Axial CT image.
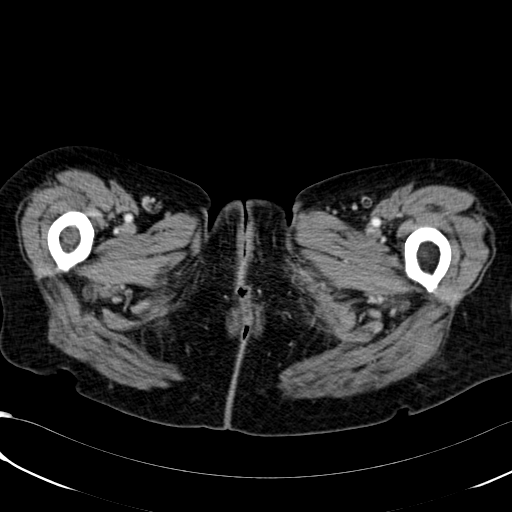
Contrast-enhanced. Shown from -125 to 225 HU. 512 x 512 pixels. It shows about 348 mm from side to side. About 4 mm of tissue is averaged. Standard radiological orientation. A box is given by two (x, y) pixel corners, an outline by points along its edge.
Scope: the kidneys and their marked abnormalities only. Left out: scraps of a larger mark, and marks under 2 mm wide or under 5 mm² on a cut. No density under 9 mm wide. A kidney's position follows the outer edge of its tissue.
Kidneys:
The slice lies below the level of the kidneys, by about 22 cm; no kidney tissue is cut.